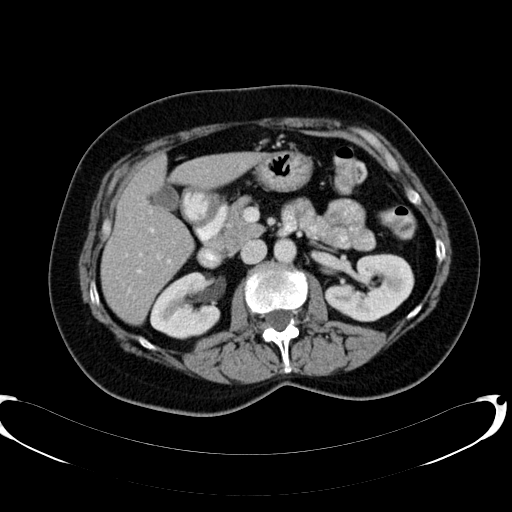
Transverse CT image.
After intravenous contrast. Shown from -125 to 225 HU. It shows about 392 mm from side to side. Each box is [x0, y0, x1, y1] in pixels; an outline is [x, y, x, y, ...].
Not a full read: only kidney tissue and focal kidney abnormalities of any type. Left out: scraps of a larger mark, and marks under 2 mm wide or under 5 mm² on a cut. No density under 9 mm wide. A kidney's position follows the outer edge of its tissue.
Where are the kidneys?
Right kidney tissue: outline [191, 273, 202, 274, 205, 277, 206, 287, 205, 290, 201, 293, 186, 296, 183, 303, 186, 306, 191, 307, 194, 312, 198, 311, 201, 307, 204, 306, 214, 306, 219, 310, 219, 321, 218, 320, 216, 324, 208, 332, 202, 334, 201, 336, 168, 336, 166, 333, 155, 329, 151, 324, 150, 317, 152, 309, 159, 296, 167, 287, 169, 287, 172, 283, 179, 280, 180, 278, 187, 276], cut through its mid portion. Left kidney tissue: outline [375, 255, 398, 256, 404, 259, 409, 264, 411, 272, 414, 276, 414, 286, 408, 298, 396, 310, 390, 313, 389, 315, 381, 317, 376, 321, 358, 321, 338, 311, 336, 308, 330, 306, 327, 297, 325, 296, 325, 291, 329, 287, 346, 285, 353, 286, 354, 289, 359, 293, 363, 295, 367, 295, 372, 290, 376, 289, 381, 285, 381, 283, 383, 282, 382, 277, 377, 276, 376, 274, 372, 274, 370, 272, 362, 274, 359, 272, 357, 266, 358, 261, 363, 257], at the level of its mid portion.
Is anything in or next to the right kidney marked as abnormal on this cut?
No. The right kidney shows no marked focal abnormality here.
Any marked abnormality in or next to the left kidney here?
No. No focal abnormality is marked in the left kidney on this image.